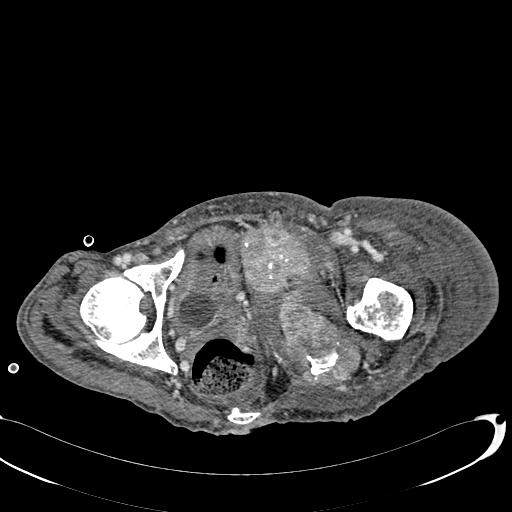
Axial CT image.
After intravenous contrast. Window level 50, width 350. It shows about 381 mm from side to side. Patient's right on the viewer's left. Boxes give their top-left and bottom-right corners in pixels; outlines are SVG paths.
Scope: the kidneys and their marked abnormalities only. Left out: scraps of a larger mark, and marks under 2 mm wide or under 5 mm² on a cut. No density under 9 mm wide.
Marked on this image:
This slice is about 13 cm below the level of the kidney and shows no kidney.